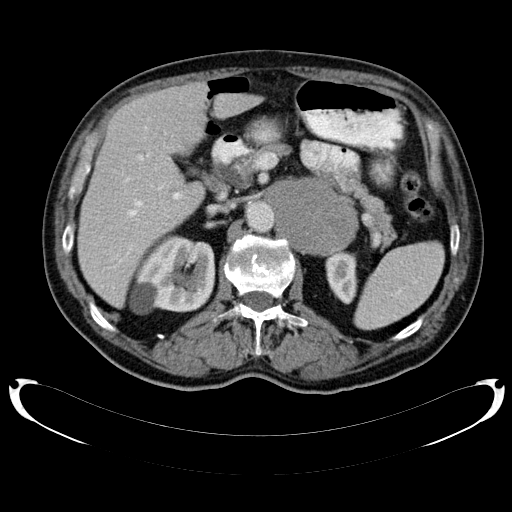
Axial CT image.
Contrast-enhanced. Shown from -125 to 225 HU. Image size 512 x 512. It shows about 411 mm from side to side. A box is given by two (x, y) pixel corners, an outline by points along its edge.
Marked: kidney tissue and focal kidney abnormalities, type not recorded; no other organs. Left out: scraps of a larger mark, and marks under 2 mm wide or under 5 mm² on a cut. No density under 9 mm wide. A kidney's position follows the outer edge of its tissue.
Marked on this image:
Right kidney tissue: outline (169, 239) (188, 240) (191, 242) (205, 243) (210, 245) (208, 247) (213, 252) (213, 288) (206, 302) (195, 310) (177, 312) (162, 309) (158, 305) (153, 309) (155, 296) (157, 293) (156, 288) (150, 283) (135, 284) (137, 275) (144, 267) (152, 254). The left renal parenchyma is at (324, 251)-(358, 306), cut through its upper pole.
[{"finding": "focal abnormality", "kidney": "right", "site": "posterolateral part", "size": "27 by 21 mm", "density": "average density 10 HU, near water density", "location": "(129, 282)-(158, 315)"}]
The left kidney shows no marked focal abnormality here.